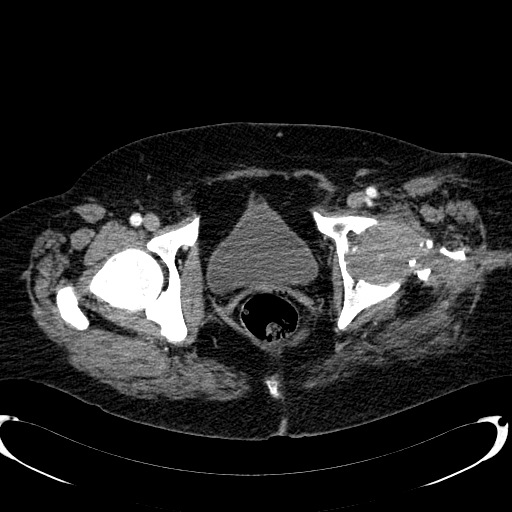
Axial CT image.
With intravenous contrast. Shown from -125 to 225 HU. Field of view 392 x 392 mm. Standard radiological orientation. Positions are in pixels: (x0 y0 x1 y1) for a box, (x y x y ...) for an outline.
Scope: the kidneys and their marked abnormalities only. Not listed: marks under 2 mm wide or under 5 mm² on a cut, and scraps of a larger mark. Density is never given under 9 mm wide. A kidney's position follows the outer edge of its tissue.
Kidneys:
The slice lies below the level of the kidneys, by roughly 20 cm; no kidney tissue is cut.